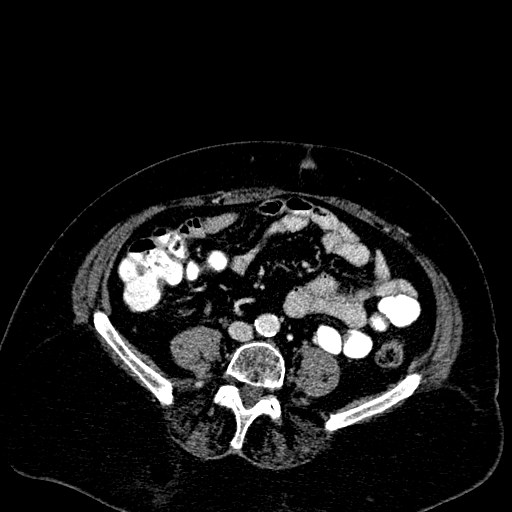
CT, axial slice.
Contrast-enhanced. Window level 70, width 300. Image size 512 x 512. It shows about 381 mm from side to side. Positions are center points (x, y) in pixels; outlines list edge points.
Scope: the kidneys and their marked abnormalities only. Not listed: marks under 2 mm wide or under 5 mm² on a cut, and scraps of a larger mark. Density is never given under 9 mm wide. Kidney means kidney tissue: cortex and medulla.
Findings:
This slice is roughly 3 cm below the level of the kidneys and shows no kidney.